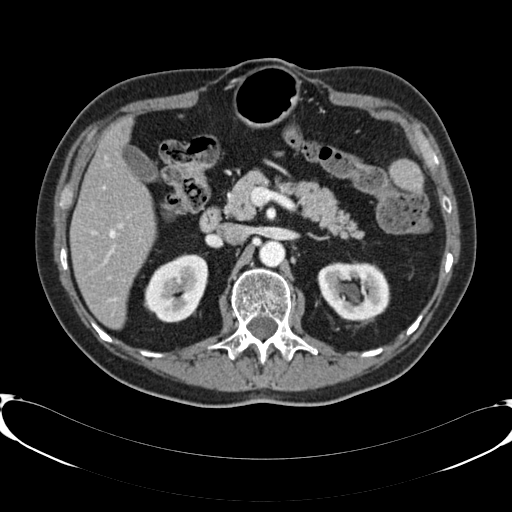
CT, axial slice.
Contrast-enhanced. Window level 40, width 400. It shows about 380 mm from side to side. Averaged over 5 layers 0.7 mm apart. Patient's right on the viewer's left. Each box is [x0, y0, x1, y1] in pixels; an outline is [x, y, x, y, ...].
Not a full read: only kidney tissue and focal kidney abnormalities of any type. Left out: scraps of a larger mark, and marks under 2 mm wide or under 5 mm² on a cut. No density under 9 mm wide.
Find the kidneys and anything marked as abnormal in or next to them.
Right kidney tissue: [144, 253, 210, 324]; the slice crosses its upper pole. Left kidney [316, 261, 391, 323], at the level of its upper pole.
No focal abnormality is marked in either kidney on this image.